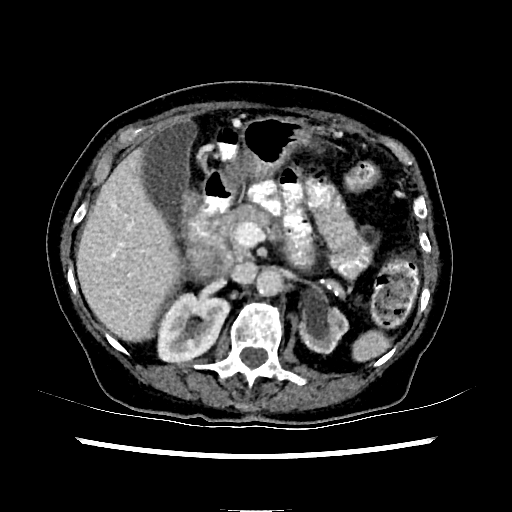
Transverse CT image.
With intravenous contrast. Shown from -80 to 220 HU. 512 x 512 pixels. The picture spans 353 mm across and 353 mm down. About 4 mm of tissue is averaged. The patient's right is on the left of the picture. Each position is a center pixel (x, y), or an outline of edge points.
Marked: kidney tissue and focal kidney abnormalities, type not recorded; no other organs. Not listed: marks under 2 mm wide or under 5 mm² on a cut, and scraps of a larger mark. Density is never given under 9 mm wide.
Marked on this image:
Right kidney tissue: outline (186, 295) (194, 295) (197, 301) (201, 304) (205, 304) (207, 301) (211, 301) (214, 299) (224, 300) (229, 304) (229, 313) (225, 317) (219, 335) (215, 342) (211, 345) (210, 349) (193, 360) (184, 362) (164, 361) (159, 357) (158, 354) (160, 330) (171, 308) (183, 296). Left kidney tissue: outline (333, 307) (338, 308) (340, 312) (345, 316) (349, 324) (349, 328) (343, 336) (338, 340) (335, 347) (332, 349) (333, 351) (331, 351) (330, 353) (318, 353) (309, 348) (304, 343) (303, 338) (299, 332) (299, 326) (304, 323) (307, 326) (307, 331) (314, 339) (321, 339) (329, 330) (330, 309).
No focal abnormality is marked in either kidney on this image.